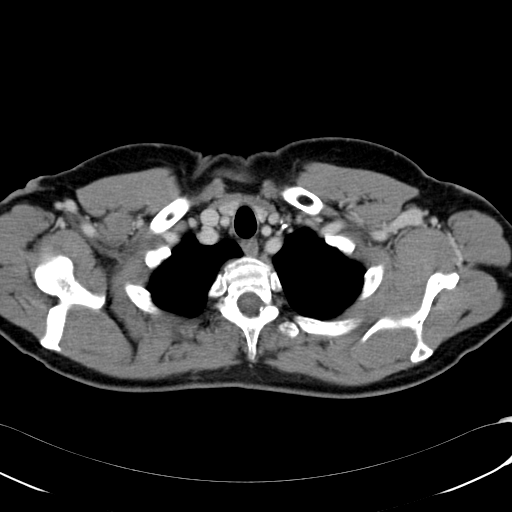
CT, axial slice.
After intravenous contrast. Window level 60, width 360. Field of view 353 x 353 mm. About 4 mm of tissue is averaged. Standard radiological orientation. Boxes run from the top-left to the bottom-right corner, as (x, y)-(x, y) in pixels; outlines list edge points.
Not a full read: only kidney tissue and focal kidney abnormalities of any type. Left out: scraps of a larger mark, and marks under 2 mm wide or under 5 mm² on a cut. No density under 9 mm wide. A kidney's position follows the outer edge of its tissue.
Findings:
The slice lies above the level of the kidneys, by roughly 25 cm; no kidney tissue is cut.